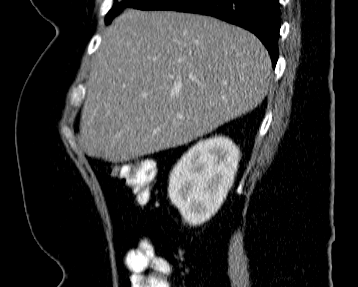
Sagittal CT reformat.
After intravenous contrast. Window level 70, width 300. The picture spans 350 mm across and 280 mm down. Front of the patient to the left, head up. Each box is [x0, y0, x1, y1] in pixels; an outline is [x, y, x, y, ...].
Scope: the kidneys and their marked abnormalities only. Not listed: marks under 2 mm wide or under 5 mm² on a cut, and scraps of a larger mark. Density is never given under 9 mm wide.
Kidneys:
Right kidney tissue: outline [217, 137, 229, 139, 238, 149, 239, 156, 236, 166, 235, 177, 232, 185, 226, 193, 219, 208, 213, 215, 201, 224, 190, 224, 186, 222, 184, 216, 171, 199, 171, 193, 169, 189, 174, 167, 191, 150, 191, 148, 197, 145, 199, 142].
No focal abnormality is marked in the right kidney on this image.